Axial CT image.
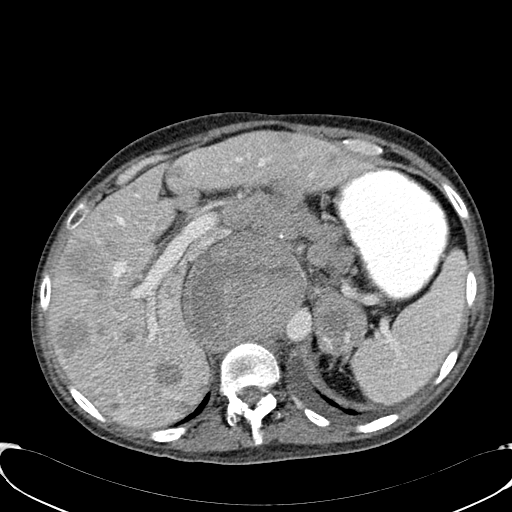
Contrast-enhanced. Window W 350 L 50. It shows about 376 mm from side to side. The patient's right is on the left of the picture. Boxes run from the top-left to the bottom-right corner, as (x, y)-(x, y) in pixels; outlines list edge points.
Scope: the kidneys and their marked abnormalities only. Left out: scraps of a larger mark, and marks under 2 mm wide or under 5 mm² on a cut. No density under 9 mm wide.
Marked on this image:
No kidney is on this slice, which lies less than 3 cm above the level of the kidneys.